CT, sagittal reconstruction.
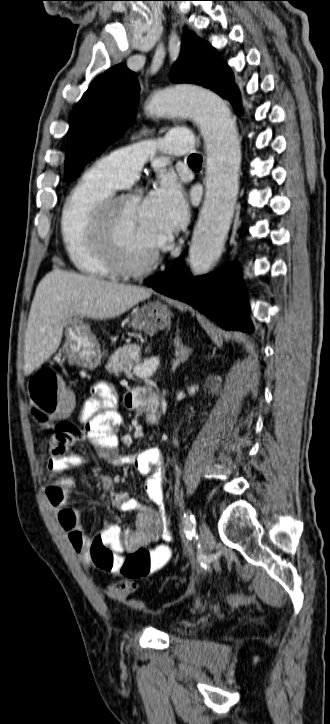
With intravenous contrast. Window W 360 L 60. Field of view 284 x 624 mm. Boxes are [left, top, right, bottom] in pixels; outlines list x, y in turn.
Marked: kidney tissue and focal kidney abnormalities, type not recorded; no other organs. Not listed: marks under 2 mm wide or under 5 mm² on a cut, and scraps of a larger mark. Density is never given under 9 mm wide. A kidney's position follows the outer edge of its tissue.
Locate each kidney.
On the left, this cut meets only the focal abnormality; it joins the kidney tissue on other slices.
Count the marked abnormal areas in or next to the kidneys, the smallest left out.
One.
- 1.9 x 1.5 cm focal abnormality of the left kidney, at [203, 373, 223, 396].